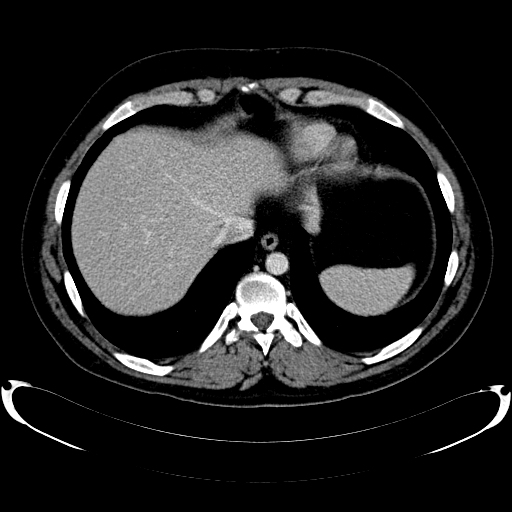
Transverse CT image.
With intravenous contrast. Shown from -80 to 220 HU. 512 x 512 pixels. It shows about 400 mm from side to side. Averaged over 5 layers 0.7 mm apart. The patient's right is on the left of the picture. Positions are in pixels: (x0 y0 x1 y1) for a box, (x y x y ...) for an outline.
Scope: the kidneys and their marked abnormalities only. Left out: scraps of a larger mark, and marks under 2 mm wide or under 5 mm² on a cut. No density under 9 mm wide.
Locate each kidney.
No kidney is on this slice, which lies about 7 cm above the level of the kidneys.
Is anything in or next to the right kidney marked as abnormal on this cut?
No.
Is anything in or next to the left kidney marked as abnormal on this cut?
No.